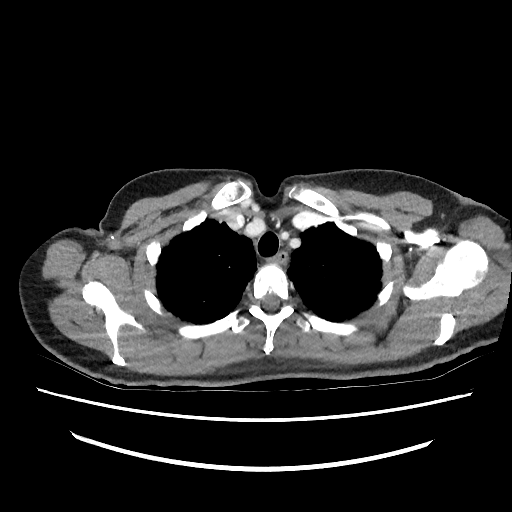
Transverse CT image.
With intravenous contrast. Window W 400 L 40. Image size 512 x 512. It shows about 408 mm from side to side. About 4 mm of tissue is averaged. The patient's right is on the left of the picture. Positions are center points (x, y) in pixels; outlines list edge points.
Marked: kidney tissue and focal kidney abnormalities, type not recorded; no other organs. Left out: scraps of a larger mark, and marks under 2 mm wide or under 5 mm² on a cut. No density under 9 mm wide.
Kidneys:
This slice is roughly 23 cm above the level of the kidneys and shows no kidney.